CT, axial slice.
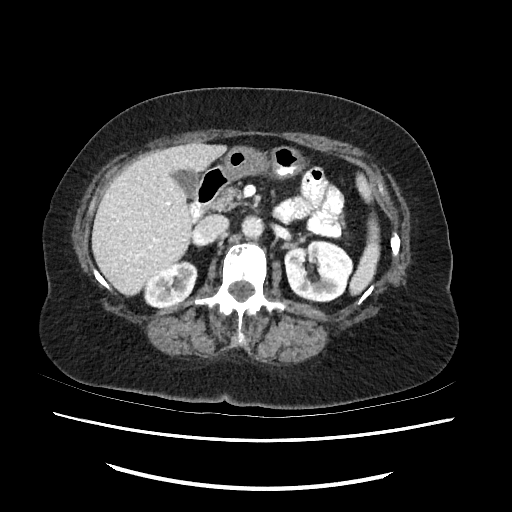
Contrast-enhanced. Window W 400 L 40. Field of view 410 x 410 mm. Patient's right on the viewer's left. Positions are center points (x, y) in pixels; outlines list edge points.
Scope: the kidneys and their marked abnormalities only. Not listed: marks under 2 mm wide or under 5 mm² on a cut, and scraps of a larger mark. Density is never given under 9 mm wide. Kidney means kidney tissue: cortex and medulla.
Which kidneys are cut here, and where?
Right kidney tissue: outline (182, 262) (188, 262) (192, 264) (197, 271) (195, 285) (190, 295) (175, 306) (162, 308) (152, 307) (145, 300) (145, 289) (149, 280) (164, 268), at the level of its upper pole. Left kidney tissue: outline (313, 242) (327, 242) (335, 245) (346, 252) (352, 261) (352, 271) (347, 280) (347, 286) (344, 293) (331, 301) (322, 302) (304, 299) (292, 290) (289, 284) (287, 276) (287, 266) (285, 266) (285, 257) (287, 253) (293, 249) (305, 250) (305, 261) (301, 264) (301, 266) (308, 275) (310, 280) (313, 283) (316, 283) (320, 279) (318, 270) (314, 263) (310, 263) (309, 258) (309, 245).
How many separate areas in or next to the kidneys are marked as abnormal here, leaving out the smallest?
None to list on this cut.
No focal abnormality is marked in the left kidney on this image.